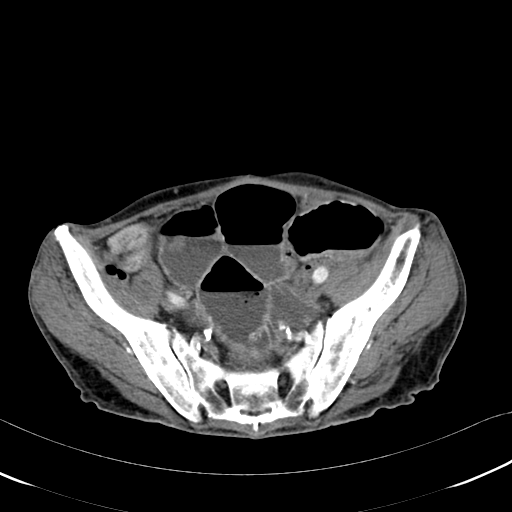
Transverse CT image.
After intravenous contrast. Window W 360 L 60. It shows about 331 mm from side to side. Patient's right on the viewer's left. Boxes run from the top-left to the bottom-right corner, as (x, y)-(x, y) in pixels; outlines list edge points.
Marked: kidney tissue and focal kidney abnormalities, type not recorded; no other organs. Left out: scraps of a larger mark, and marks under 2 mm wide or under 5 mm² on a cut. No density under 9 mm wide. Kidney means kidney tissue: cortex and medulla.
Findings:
The slice lies below the level of the kidneys, by about 13 cm; no kidney tissue is cut.